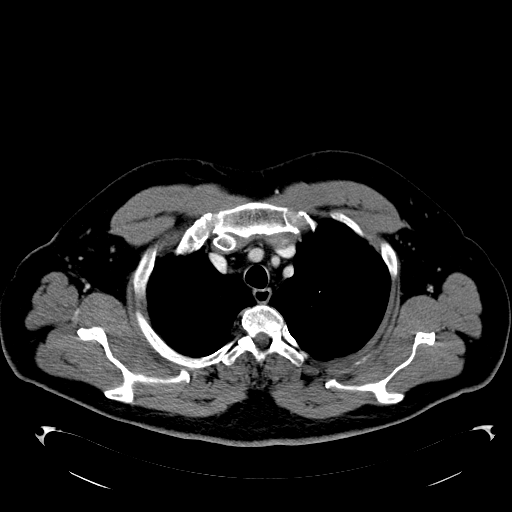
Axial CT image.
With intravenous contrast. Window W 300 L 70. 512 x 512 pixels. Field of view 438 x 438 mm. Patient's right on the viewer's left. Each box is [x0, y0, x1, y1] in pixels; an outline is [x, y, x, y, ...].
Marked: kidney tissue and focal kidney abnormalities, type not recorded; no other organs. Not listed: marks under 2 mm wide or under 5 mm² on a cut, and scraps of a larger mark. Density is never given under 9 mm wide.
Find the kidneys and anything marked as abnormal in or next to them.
No kidney is on this slice, which lies about 24 cm above the level of the kidneys.